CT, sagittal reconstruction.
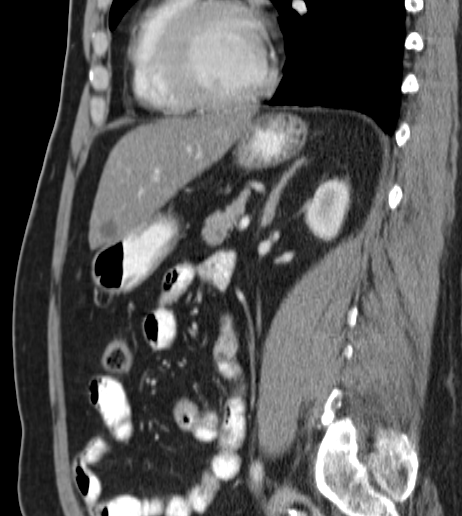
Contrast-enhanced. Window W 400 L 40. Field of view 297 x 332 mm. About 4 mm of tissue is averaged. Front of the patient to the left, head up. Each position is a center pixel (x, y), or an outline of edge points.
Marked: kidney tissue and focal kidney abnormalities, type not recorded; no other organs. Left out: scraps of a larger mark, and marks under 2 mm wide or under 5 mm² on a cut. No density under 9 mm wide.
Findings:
Left kidney tissue: outline (327, 182) (343, 182) (346, 184) (348, 190) (347, 207) (341, 223) (341, 230) (338, 235) (331, 240) (320, 238) (307, 222) (307, 214) (312, 199) (318, 190) (322, 187) (321, 185).
The left kidney shows no marked focal lesion here.